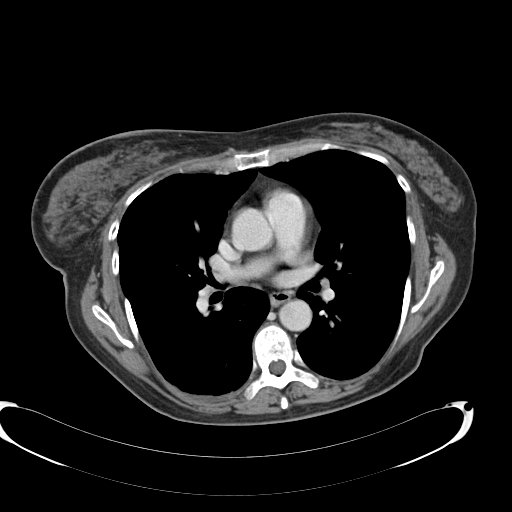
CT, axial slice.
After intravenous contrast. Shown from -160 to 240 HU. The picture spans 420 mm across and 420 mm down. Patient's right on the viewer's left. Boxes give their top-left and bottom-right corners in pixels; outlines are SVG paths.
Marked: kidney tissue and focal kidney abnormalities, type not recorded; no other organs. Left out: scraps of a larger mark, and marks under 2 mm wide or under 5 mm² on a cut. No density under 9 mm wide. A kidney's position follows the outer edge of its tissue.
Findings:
The slice lies above the level of the kidneys, by about 13 cm; no kidney tissue is cut.